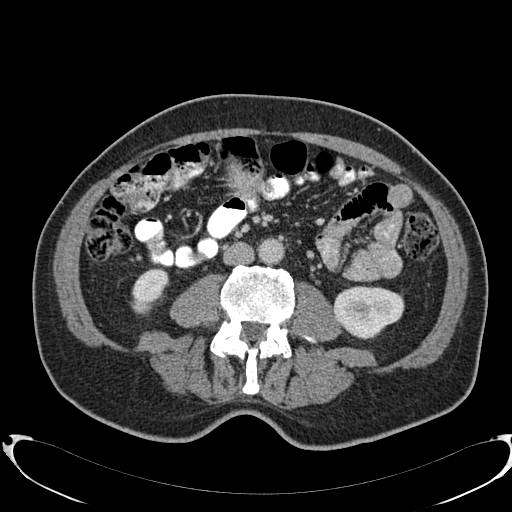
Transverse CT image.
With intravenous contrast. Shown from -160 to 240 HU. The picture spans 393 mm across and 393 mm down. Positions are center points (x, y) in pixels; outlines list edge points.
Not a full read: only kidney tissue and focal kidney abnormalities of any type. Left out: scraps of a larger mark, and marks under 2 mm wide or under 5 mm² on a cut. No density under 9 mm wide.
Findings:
Right kidney tissue: outline (151, 270) (162, 270) (167, 272) (168, 283) (165, 286) (158, 300) (152, 303) (150, 309) (146, 313) (138, 313) (134, 309) (133, 293) (134, 285) (137, 282) (139, 277); the slice crosses its lower third. Left kidney tissue: outline (356, 287) (386, 289) (387, 291) (397, 294) (401, 297) (401, 299) (404, 302) (403, 314) (396, 322) (388, 324) (378, 335) (370, 337) (369, 339) (362, 339) (361, 337) (350, 334) (339, 319) (336, 317) (335, 302) (337, 296) (341, 292); the slice crosses its lower third.
No focal abnormality is marked in either kidney on this image.